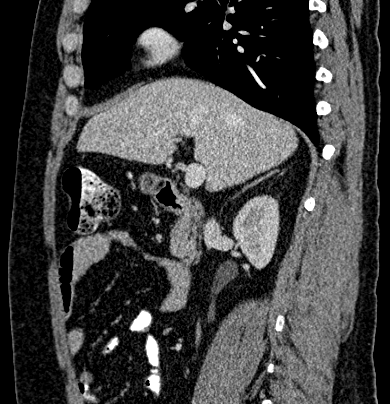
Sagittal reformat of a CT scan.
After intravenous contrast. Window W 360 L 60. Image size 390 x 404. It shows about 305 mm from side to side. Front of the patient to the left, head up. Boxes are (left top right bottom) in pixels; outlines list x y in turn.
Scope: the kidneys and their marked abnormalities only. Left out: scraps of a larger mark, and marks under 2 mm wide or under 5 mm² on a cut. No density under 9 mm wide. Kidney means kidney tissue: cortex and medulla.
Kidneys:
The right renal parenchyma is at (231 193 281 271).
The right kidney shows no marked lesion here.